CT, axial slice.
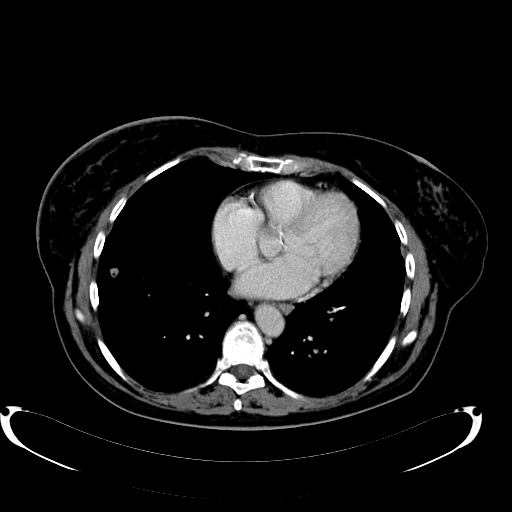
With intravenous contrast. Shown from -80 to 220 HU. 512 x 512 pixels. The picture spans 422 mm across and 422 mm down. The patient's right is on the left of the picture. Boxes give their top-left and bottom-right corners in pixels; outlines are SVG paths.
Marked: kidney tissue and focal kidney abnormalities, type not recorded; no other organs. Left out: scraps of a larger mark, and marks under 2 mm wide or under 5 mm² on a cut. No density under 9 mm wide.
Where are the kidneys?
No kidney is on this slice, which lies roughly 8 cm above the level of the kidneys.
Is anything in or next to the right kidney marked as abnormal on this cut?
No.
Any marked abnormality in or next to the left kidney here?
No.